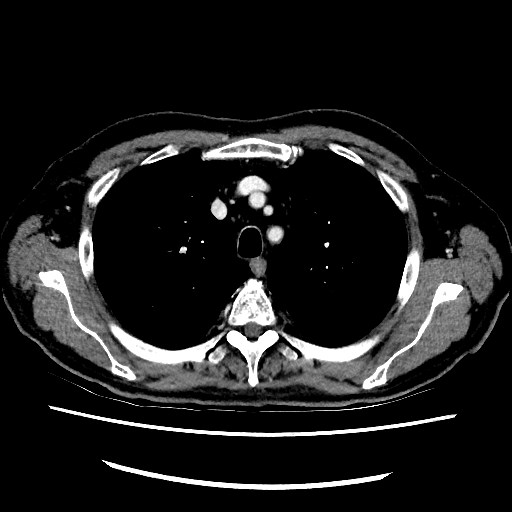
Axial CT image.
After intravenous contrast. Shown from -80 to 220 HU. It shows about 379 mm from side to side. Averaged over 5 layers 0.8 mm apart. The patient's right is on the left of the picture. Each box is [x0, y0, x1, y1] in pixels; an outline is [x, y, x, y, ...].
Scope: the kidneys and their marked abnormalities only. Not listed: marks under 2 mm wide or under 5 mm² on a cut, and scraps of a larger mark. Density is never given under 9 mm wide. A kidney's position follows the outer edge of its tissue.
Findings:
The slice lies above the level of the kidneys, by about 22 cm; no kidney tissue is cut.